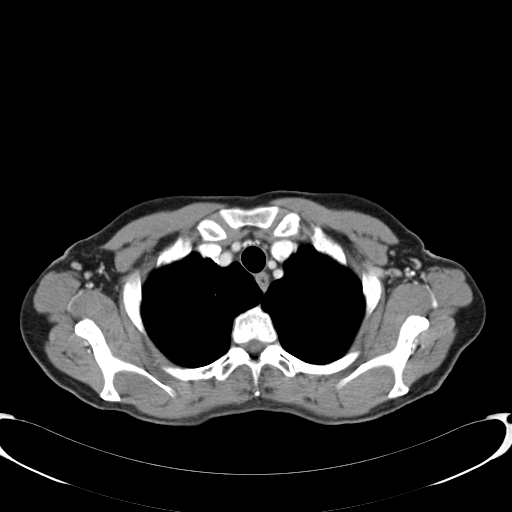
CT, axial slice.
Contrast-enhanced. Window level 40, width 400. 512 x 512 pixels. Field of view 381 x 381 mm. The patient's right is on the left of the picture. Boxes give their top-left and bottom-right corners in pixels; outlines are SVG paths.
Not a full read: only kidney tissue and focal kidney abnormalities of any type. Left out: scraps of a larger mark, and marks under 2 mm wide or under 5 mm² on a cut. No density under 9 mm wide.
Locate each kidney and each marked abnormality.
The slice lies above the level of the kidneys, by about 25 cm; no kidney tissue is cut.